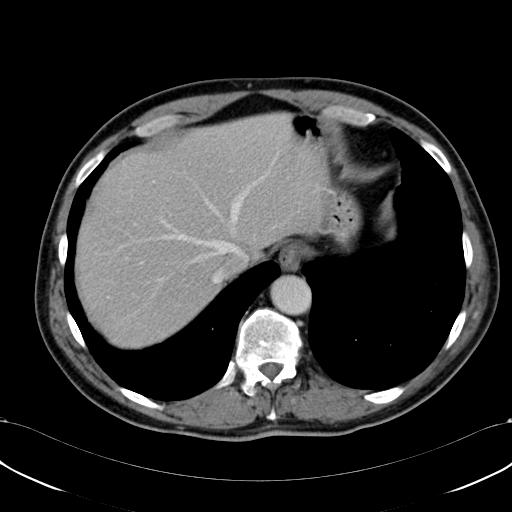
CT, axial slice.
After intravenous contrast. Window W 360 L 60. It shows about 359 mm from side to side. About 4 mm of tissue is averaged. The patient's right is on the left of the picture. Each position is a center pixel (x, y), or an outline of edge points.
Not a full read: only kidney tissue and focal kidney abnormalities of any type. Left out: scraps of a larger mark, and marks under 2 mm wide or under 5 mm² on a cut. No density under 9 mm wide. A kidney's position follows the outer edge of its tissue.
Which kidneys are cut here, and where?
The slice lies above the level of the kidneys, by roughly 6 cm; no kidney tissue is cut.
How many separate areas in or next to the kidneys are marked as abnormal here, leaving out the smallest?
None.